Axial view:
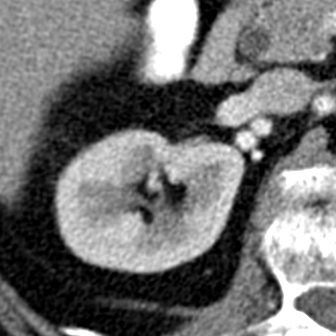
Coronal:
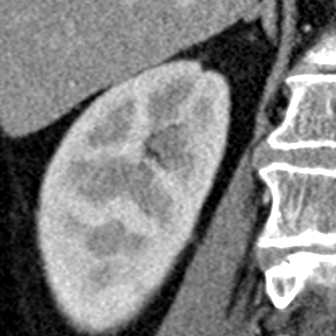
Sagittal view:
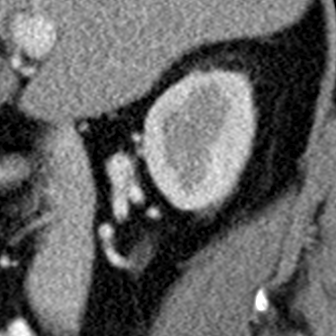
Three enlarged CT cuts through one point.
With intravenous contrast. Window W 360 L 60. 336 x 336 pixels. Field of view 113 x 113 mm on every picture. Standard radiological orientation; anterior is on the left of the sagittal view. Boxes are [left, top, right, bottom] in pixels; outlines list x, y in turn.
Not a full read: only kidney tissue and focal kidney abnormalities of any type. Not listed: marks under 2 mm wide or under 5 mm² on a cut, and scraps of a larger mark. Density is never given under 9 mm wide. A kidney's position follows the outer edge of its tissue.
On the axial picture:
Right kidney tissue: outline [129, 131, 156, 133, 168, 144, 168, 157, 170, 159, 173, 158, 185, 148, 197, 143, 228, 145, 230, 149, 238, 151, 241, 156, 245, 158, 245, 175, 241, 177, 239, 193, 235, 195, 233, 204, 229, 209, 225, 226, 221, 229, 219, 237, 212, 245, 196, 255, 195, 258, 184, 261, 183, 264, 151, 273, 116, 271, 106, 267, 89, 264, 87, 261, 80, 258, 80, 256, 69, 247, 68, 242, 64, 238, 56, 208, 58, 182, 67, 166, 81, 152, 86, 151, 102, 140, 111, 137, 114, 134].
No focal abnormality is recorded in the right kidney on this cut.
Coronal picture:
Right kidney tissue: outline [183, 56, 196, 56, 201, 58, 203, 65, 206, 68, 219, 73, 227, 82, 229, 91, 229, 120, 225, 148, 218, 170, 202, 203, 188, 241, 157, 290, 143, 304, 138, 313, 123, 325, 109, 332, 89, 332, 76, 325, 60, 307, 46, 275, 40, 240, 41, 197, 45, 175, 69, 130, 97, 98, 121, 80, 133, 77, 143, 70, 152, 69, 158, 65, 171, 62].
The right kidney shows no marked focal abnormality here.
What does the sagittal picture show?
Right kidney tissue: outline [210, 63, 217, 63, 225, 68, 237, 71, 247, 79, 252, 92, 254, 130, 248, 156, 231, 192, 213, 209, 201, 214, 193, 214, 177, 209, 160, 193, 151, 178, 149, 165, 143, 152, 142, 136, 145, 129, 145, 121, 152, 106, 158, 99, 180, 79, 186, 77, 198, 68, 206, 67].
The right kidney shows no marked focal abnormality here.